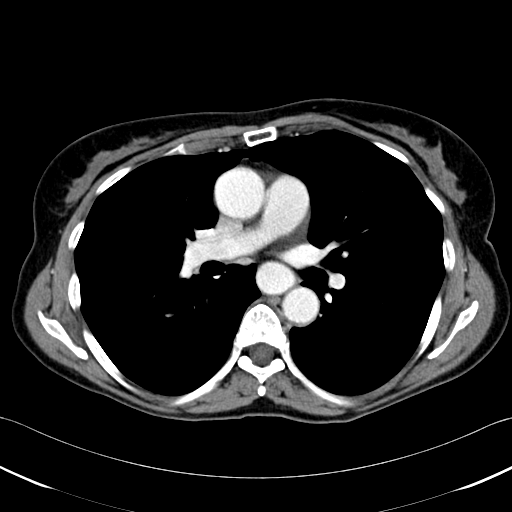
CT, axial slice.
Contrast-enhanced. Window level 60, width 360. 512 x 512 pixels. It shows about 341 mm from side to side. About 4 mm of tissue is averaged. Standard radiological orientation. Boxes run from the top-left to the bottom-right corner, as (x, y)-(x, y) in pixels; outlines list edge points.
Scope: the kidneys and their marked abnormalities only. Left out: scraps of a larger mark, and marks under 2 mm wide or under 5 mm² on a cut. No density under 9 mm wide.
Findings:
The slice lies above the level of the kidneys, by roughly 11 cm; no kidney tissue is cut.